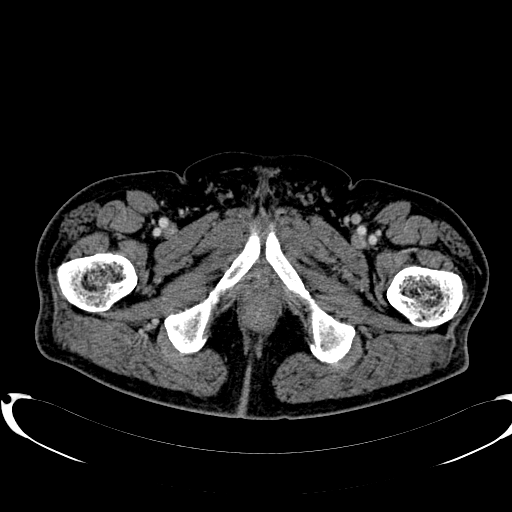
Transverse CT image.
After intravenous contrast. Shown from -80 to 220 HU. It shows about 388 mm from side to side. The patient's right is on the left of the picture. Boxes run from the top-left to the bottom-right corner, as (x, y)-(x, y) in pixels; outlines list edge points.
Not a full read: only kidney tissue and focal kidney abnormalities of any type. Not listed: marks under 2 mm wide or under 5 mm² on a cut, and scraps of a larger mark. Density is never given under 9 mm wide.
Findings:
The slice lies below the level of the kidneys, by about 20 cm; no kidney tissue is cut.